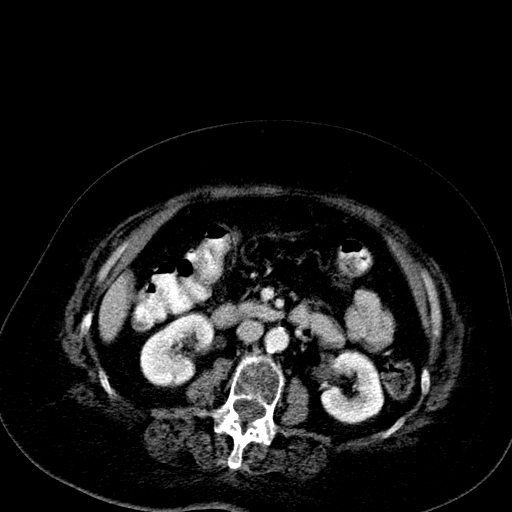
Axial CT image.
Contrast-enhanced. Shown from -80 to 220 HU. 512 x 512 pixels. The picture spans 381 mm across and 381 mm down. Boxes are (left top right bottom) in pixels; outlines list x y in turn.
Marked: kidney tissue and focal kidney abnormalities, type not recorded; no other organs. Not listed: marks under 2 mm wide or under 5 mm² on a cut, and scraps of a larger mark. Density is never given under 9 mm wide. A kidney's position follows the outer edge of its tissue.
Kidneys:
Right kidney (139 312 216 388); the slice crosses its interpolar region. Left kidney tissue: (319 350 386 425), cut through its interpolar region.
No lesion is recorded in either kidney on this cut.